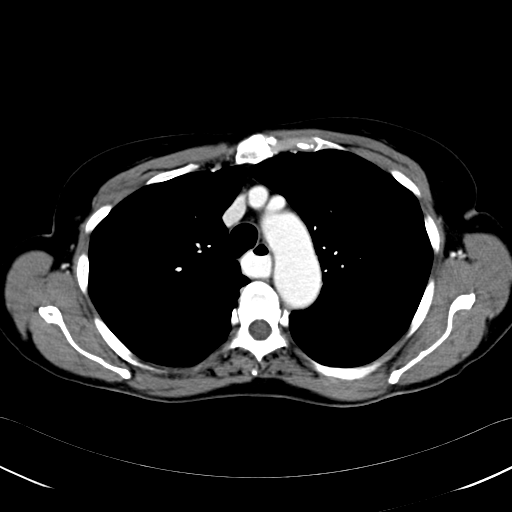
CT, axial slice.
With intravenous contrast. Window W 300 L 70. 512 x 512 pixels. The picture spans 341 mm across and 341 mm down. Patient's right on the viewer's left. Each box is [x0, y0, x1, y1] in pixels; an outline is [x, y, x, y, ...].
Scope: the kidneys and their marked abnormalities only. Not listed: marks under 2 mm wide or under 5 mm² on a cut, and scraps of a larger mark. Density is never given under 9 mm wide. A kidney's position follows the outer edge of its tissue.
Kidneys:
The slice lies above the level of the kidneys, by about 16 cm; no kidney tissue is cut.